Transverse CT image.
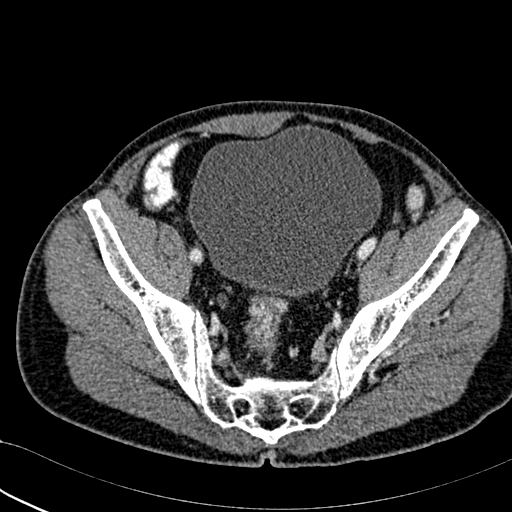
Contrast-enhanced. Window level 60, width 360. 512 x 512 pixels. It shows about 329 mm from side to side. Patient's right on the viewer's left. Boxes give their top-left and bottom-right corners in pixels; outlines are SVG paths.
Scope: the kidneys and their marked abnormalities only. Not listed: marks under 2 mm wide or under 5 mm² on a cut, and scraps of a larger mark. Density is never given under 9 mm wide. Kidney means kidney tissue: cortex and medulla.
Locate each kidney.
This slice is roughly 12 cm below the level of the kidney and shows no kidney.
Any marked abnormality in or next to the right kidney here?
No.
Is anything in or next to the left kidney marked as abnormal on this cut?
No.